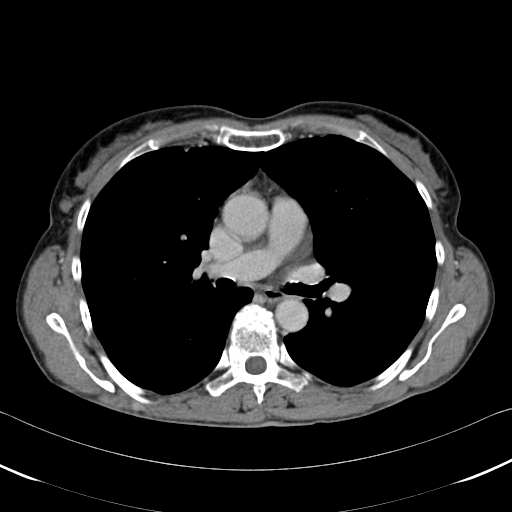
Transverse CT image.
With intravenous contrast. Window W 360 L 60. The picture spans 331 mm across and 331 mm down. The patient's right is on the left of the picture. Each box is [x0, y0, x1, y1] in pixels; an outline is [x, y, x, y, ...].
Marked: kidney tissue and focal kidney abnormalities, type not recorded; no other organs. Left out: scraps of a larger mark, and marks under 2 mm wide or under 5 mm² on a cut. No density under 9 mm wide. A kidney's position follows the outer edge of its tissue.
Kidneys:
The slice lies above the level of the kidneys, by roughly 14 cm; no kidney tissue is cut.